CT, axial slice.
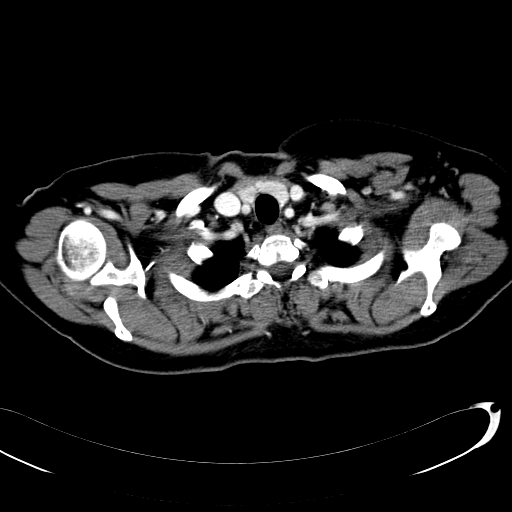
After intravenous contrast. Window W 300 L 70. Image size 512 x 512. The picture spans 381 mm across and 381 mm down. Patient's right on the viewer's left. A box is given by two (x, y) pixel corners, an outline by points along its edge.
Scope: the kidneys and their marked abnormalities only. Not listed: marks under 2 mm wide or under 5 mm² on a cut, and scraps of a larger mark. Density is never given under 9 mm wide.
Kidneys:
No kidney is on this slice, which lies roughly 26 cm above the level of the kidneys.